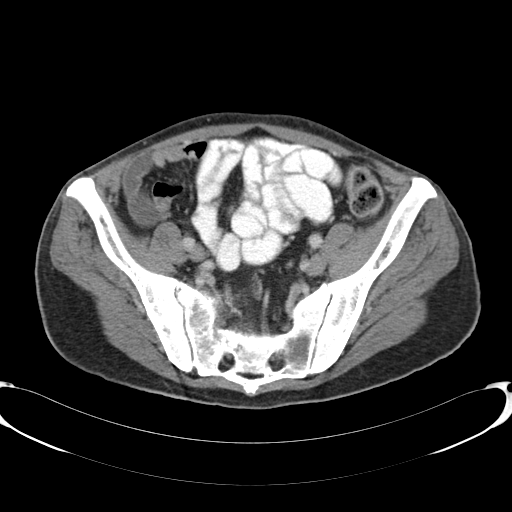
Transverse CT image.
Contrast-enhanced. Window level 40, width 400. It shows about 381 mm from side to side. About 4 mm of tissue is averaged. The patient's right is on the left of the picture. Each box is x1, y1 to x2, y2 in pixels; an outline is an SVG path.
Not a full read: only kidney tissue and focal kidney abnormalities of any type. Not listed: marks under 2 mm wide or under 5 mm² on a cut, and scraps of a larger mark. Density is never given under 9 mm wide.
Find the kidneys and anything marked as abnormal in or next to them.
The slice lies below the level of the kidneys, by roughly 11 cm; no kidney tissue is cut.